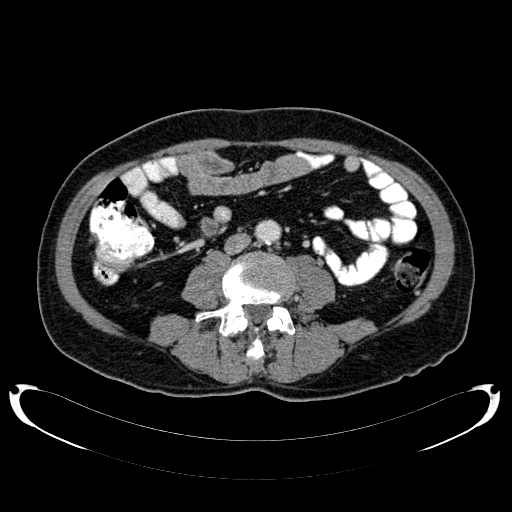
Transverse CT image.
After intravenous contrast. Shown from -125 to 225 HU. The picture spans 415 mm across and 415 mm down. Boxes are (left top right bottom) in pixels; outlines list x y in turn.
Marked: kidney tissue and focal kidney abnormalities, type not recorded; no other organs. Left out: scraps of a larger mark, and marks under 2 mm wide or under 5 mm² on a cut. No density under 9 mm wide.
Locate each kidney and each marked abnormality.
No kidney is on this slice, which lies less than 3 cm below the level of the kidneys.